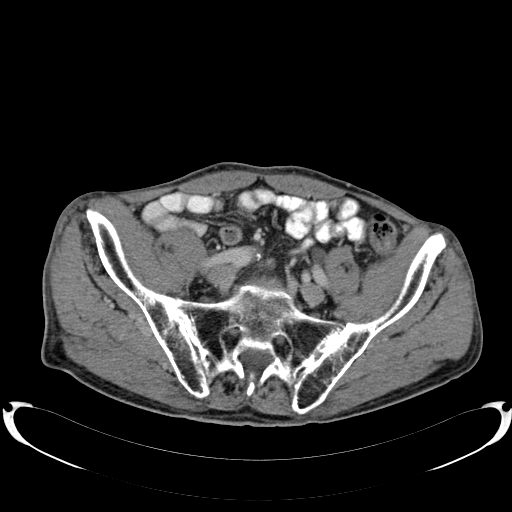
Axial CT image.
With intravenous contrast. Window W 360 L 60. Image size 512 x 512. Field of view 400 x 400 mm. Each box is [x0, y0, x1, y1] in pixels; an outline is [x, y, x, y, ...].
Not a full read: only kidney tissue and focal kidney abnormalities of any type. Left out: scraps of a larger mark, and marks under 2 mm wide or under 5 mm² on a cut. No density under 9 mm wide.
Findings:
The slice lies below the level of the kidneys, by about 7 cm; no kidney tissue is cut.